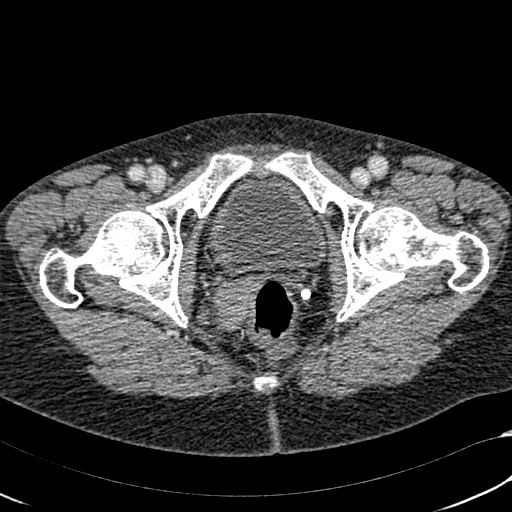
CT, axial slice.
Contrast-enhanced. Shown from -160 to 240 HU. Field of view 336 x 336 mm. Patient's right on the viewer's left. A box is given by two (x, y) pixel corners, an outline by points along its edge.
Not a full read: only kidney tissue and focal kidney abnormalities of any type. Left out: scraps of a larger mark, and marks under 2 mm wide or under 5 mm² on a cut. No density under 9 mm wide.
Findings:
The slice lies below the level of the kidneys, by about 16 cm; no kidney tissue is cut.